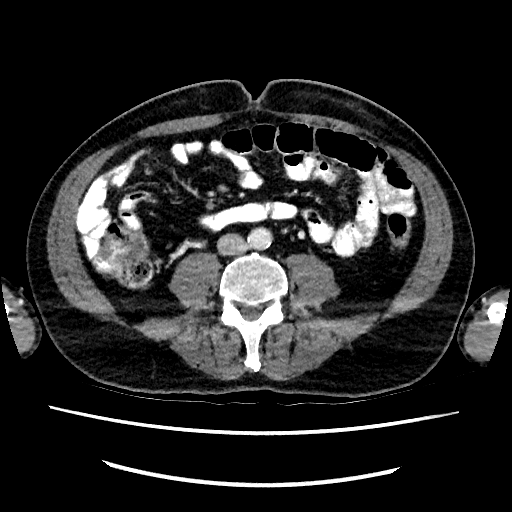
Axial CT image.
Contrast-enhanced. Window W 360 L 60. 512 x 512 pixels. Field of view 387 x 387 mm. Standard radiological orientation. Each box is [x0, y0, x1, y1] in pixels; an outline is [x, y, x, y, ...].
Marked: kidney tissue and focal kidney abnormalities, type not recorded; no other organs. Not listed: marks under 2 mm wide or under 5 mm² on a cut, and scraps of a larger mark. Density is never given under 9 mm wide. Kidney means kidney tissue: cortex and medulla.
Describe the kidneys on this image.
No kidney is on this slice, which lies roughly 3 cm below the level of the kidney.